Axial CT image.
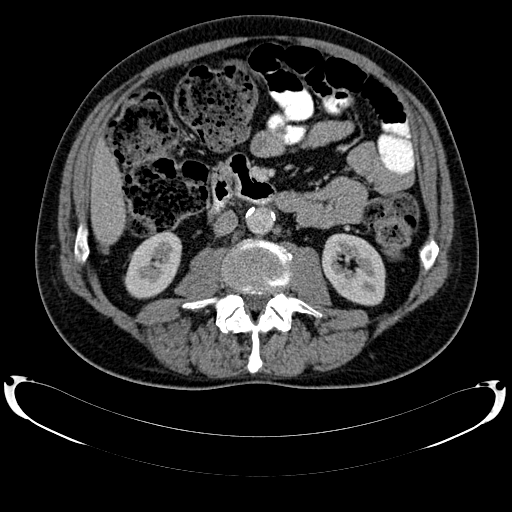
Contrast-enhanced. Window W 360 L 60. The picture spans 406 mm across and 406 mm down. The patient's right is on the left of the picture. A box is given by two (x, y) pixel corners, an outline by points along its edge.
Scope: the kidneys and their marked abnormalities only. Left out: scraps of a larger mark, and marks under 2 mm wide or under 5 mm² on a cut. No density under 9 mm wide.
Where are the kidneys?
Right kidney tissue: outline (158, 233) (173, 233) (181, 239) (182, 255) (180, 266) (174, 278) (163, 291) (151, 298) (136, 298) (129, 293) (125, 285) (126, 270) (138, 246) (147, 240) (149, 237) (156, 236), at the level of its lower pole. Left kidney tissue: outline (334, 233) (345, 233) (356, 236) (367, 242) (379, 253) (384, 262) (386, 271) (386, 291) (384, 299) (380, 305) (360, 305) (349, 301) (337, 293) (327, 280) (323, 271) (322, 254) (325, 242) (331, 235) (334, 235).
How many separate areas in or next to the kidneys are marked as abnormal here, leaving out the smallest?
None to list on this cut.
The right kidney shows no marked focal lesion here.